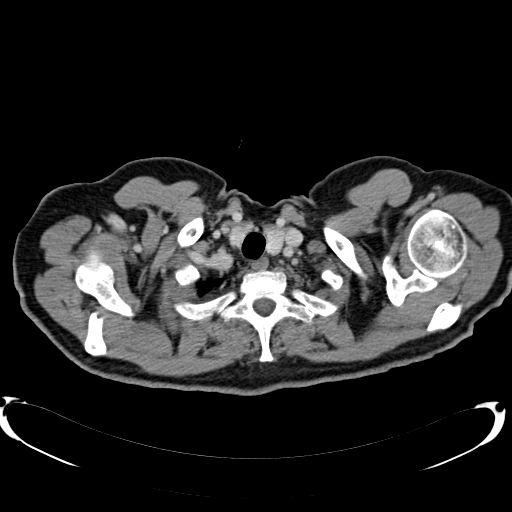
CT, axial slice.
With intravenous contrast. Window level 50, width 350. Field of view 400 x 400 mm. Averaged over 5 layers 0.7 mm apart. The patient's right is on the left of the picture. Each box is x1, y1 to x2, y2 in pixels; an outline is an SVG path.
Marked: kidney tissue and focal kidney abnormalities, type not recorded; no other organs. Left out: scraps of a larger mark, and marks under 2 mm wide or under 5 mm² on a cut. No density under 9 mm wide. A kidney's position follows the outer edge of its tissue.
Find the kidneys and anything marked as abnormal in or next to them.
The slice lies above the level of the kidneys, by roughly 23 cm; no kidney tissue is cut.